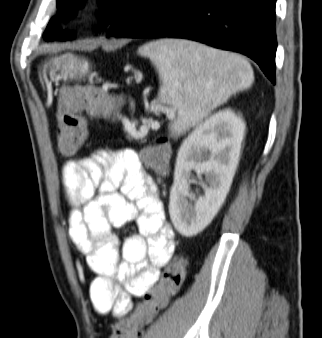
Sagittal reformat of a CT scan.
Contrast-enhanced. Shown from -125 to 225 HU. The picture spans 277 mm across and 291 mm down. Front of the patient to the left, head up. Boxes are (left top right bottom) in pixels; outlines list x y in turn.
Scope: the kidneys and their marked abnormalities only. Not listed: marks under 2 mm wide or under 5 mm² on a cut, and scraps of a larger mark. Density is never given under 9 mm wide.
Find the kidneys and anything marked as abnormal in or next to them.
Left kidney tissue: outline (225 109 232 109 237 115 241 115 246 124 246 133 242 144 240 160 237 165 234 178 225 202 221 206 218 213 211 223 201 233 195 237 186 238 176 231 169 215 169 196 171 185 174 181 174 171 178 150 184 140 191 134 192 131 198 125 214 113).
Lesion of the left kidney, upper pole, at (233 107 241 113).
Left renal lesion, at point (237, 114); drawn on only a few slices.